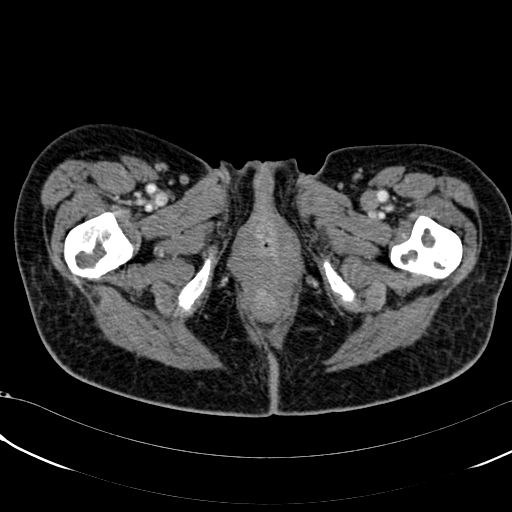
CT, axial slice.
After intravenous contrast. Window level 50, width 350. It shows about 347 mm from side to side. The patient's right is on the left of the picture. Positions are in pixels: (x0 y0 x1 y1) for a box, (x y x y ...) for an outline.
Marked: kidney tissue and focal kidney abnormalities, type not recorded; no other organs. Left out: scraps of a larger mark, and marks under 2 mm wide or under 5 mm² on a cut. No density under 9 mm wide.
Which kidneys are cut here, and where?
No kidney is on this slice, which lies about 20 cm below the level of the kidneys.
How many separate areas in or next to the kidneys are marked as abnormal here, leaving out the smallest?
None.